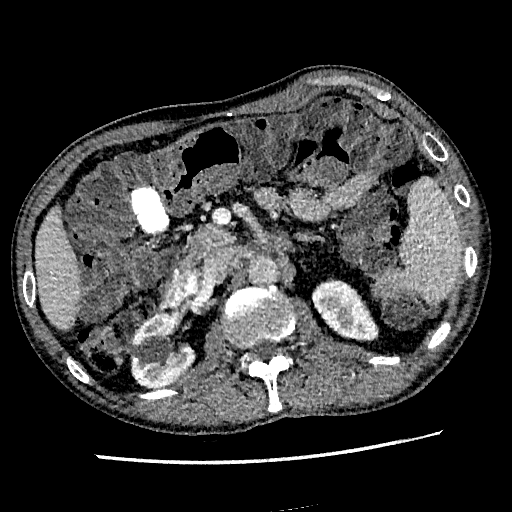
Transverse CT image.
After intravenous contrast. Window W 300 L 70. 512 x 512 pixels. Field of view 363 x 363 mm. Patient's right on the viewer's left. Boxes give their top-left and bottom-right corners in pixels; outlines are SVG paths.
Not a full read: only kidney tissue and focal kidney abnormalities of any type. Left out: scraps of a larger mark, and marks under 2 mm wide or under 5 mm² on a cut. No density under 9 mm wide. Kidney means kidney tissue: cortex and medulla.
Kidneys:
Right kidney tissue: outline M158 314H171L168 315L171 316L177 322L176 328L171 333L165 336L157 335L146 338L141 344L138 345L135 350V356L139 359V364L142 367H143L146 364H159L158 367H154L152 369L154 372L161 369V370L162 367L166 368L167 360L170 354L173 353L175 357L178 355V351H174V348L176 347L177 349L180 344H185L193 350L194 360L190 367L174 382L161 388H147L141 385L132 374V344L138 331L142 326L148 320L157 316Z. The left renal parenchyma is at x1=311 y1=279 x2=380 y2=342, at the level of its upper pole.
Focal abnormality of the right kidney, 32 by 26 mm, at x1=134 y1=332 x2=179 y2=373; attenuation near 25 HU, lower than the kidney tissue beside it (about 150 HU).
No focal abnormality is recorded in the left kidney on this cut.